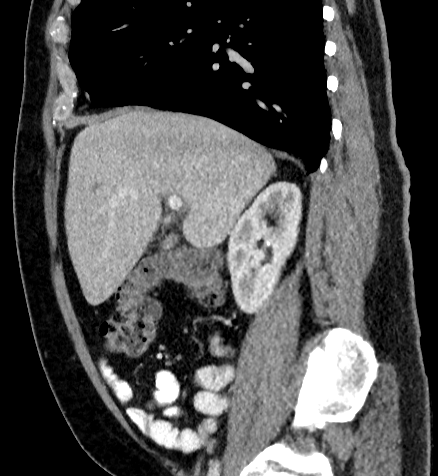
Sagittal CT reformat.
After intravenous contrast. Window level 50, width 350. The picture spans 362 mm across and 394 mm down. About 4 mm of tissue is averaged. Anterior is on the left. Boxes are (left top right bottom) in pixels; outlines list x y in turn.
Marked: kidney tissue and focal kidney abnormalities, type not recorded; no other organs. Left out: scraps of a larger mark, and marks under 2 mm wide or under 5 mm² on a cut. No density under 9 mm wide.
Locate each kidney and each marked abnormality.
Right kidney tissue: outline (278 181 287 181 291 184 296 184 301 192 302 206 297 238 289 256 285 261 284 266 278 277 278 280 266 304 257 312 253 314 247 314 240 310 237 305 232 286 231 272 228 266 227 255 229 250 231 232 237 221 245 213 257 197 264 190).
No lesion is recorded in the right kidney on this cut.